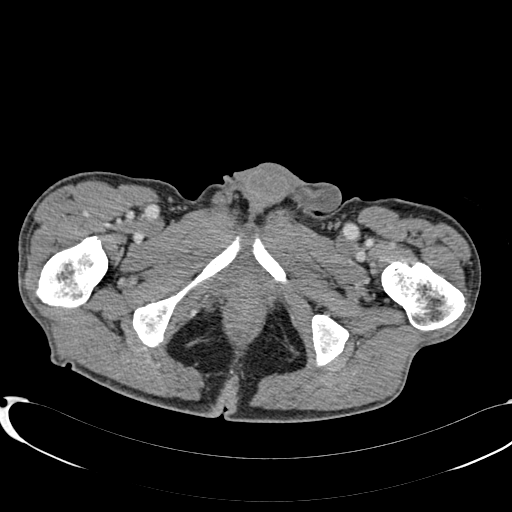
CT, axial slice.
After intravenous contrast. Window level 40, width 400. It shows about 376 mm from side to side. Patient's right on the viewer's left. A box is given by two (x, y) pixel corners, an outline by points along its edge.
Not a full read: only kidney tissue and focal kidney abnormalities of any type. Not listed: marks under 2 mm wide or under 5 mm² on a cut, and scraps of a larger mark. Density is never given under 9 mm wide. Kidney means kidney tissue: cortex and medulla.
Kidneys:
This slice is roughly 23 cm below the level of the kidneys and shows no kidney.